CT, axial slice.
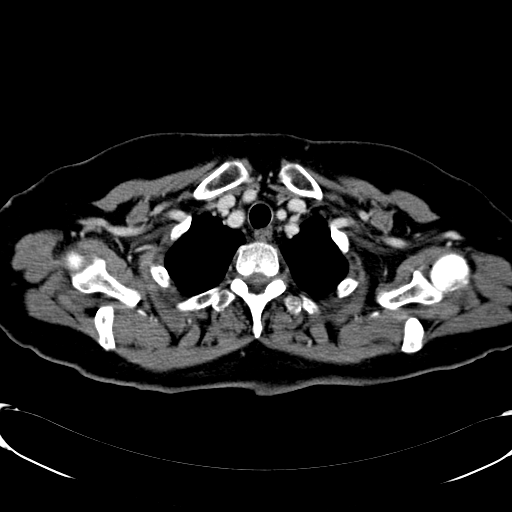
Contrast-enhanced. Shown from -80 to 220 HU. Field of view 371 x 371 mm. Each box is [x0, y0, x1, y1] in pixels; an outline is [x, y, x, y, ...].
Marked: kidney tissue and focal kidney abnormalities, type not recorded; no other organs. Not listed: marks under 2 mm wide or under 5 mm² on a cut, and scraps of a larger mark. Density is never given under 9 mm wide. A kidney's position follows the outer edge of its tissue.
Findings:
No kidney is on this slice, which lies about 22 cm above the level of the kidneys.